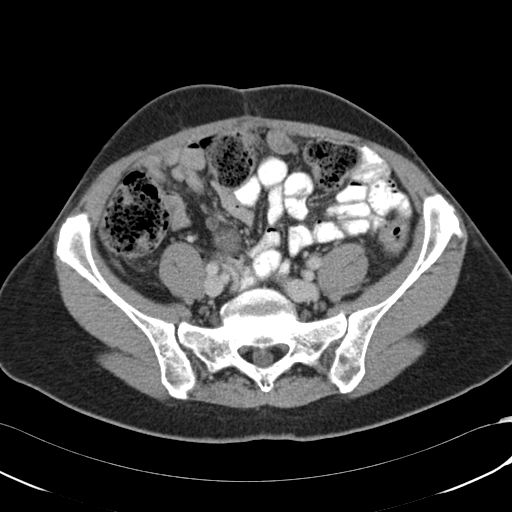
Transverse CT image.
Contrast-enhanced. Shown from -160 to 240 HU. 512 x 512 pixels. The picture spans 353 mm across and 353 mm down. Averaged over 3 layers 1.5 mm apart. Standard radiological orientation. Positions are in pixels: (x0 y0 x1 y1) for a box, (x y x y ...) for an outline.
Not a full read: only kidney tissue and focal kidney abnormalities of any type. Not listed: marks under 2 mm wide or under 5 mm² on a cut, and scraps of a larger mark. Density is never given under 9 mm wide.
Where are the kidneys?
No kidney is on this slice, which lies roughly 6 cm below the level of the kidneys.
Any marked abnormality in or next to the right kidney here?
No.
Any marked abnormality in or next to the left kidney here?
No.